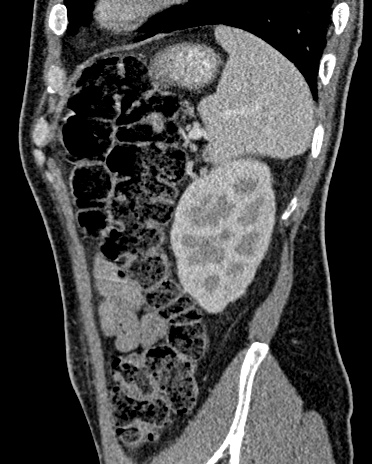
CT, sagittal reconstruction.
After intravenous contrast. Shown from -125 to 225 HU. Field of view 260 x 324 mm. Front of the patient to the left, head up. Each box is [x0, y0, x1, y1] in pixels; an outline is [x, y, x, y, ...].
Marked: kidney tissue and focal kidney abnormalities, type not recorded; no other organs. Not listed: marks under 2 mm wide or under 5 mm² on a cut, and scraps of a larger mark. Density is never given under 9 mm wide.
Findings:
Left kidney [168, 156, 278, 316].
The left kidney shows no marked lesion here.